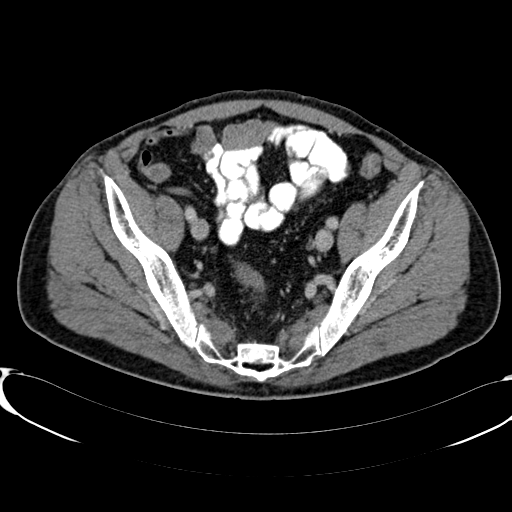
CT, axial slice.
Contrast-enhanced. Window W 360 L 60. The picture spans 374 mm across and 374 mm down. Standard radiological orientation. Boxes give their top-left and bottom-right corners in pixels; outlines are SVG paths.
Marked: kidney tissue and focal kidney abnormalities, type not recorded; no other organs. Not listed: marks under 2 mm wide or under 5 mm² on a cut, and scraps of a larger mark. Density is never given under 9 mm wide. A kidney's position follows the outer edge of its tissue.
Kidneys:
This slice is roughly 13 cm below the level of the kidneys and shows no kidney.